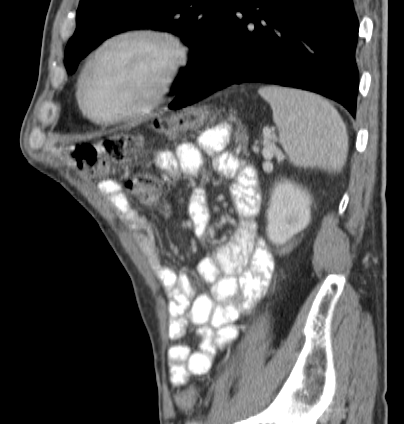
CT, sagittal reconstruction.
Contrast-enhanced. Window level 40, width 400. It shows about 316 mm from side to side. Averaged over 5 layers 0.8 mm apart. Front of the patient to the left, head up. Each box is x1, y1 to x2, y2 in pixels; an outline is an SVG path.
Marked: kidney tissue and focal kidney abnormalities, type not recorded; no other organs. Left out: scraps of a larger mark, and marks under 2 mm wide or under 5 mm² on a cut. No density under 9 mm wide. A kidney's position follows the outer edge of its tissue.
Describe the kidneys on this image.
Left kidney x1=264 y1=178 x2=314 y2=252.
The left kidney shows no marked lesion here.